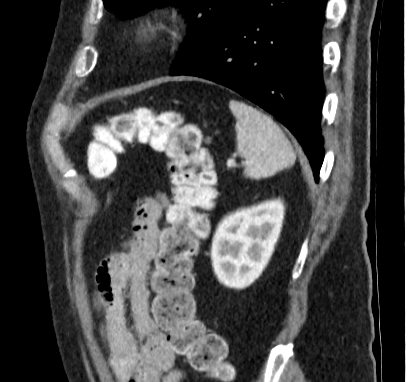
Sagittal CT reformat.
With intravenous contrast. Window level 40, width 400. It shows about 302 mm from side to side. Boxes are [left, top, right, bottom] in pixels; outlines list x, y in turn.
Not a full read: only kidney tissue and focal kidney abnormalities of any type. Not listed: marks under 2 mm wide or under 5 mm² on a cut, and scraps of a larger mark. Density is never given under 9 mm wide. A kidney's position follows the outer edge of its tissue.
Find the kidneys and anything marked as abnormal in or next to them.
Left kidney tissue: outline [272, 200, 279, 200, 283, 203, 284, 219, 279, 239, 269, 259, 268, 264, 260, 276, 249, 286, 243, 289, 226, 287, 216, 277, 212, 266, 211, 246, 218, 225, 223, 219, 240, 209, 245, 209].
No lesion is recorded in the left kidney on this cut.